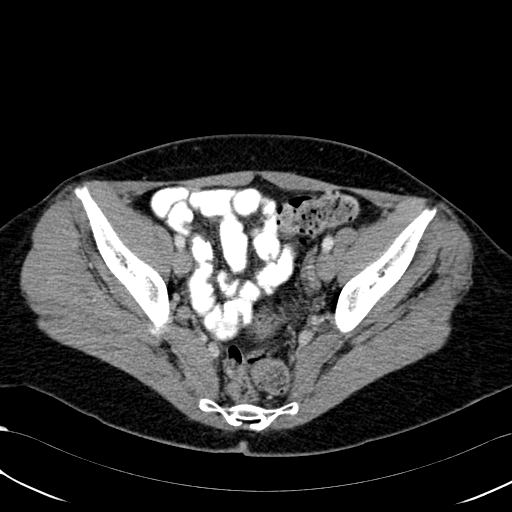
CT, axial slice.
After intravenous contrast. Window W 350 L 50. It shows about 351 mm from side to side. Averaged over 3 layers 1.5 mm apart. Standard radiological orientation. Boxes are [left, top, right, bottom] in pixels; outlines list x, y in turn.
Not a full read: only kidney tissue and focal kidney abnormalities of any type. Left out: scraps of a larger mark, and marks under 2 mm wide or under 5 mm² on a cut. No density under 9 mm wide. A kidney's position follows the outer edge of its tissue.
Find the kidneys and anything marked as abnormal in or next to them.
This slice is about 12 cm below the level of the kidneys and shows no kidney.